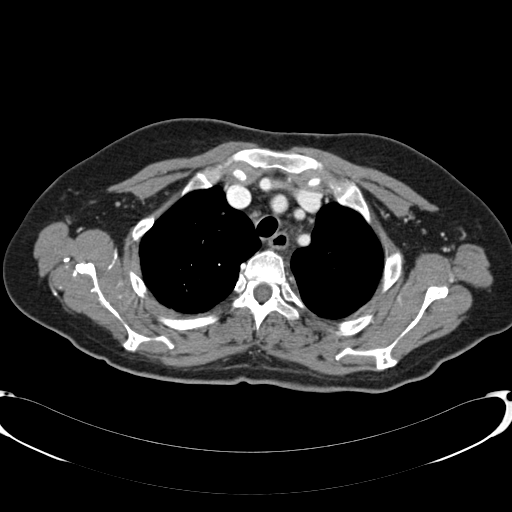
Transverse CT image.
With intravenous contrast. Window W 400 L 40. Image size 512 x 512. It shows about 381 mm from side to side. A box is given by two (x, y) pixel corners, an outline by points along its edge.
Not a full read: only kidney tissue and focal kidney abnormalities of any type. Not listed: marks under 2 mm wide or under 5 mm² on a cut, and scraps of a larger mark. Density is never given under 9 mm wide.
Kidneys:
This slice is about 17 cm above the level of the kidneys and shows no kidney.